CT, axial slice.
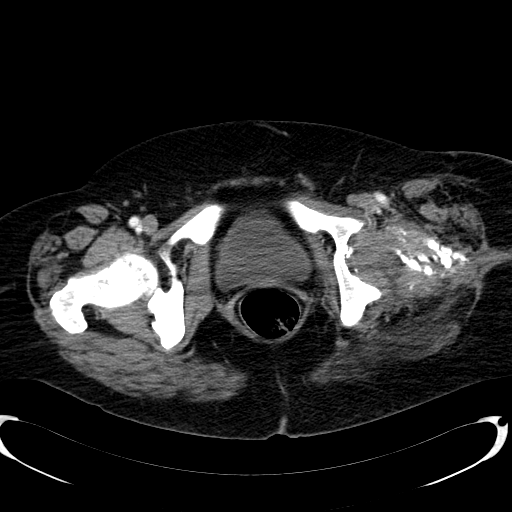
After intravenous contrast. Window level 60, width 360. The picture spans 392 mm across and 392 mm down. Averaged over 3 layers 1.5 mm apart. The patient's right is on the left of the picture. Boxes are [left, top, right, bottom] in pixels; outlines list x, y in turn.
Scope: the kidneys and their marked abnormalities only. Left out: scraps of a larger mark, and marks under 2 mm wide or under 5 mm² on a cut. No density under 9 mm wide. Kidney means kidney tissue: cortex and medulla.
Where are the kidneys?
No kidney is on this slice, which lies about 21 cm below the level of the kidneys.
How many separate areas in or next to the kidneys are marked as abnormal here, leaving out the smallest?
None.